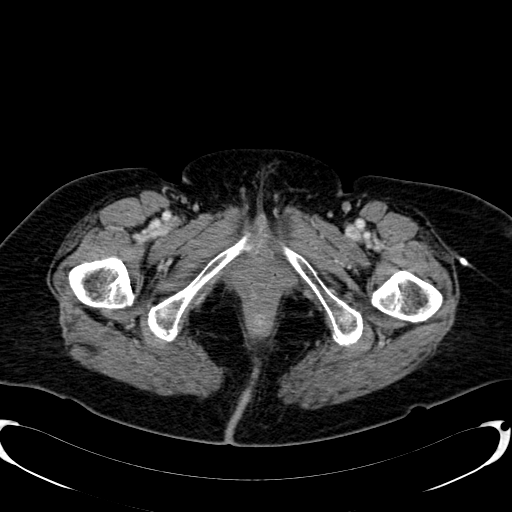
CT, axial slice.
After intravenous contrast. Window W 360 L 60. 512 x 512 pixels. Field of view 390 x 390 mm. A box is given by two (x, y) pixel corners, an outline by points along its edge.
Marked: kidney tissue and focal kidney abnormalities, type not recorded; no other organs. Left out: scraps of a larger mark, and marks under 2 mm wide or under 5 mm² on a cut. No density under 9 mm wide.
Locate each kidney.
The slice lies below the level of the kidney, by about 21 cm; no kidney tissue is cut.
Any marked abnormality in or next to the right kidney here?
No.
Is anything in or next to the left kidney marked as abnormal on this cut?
No.